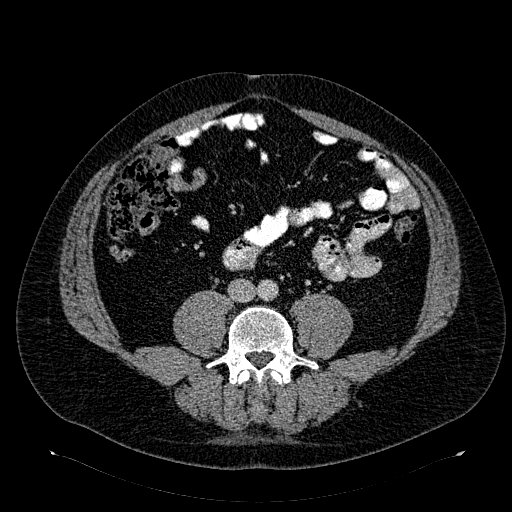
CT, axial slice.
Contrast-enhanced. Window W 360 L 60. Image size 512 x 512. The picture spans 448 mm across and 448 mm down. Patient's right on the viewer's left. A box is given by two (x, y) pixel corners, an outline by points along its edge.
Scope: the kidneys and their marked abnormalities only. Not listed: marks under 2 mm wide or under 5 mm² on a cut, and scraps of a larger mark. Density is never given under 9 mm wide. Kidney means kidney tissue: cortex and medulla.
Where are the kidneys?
This slice is less than 3 cm below the level of the kidneys and shows no kidney.
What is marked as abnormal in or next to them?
None.